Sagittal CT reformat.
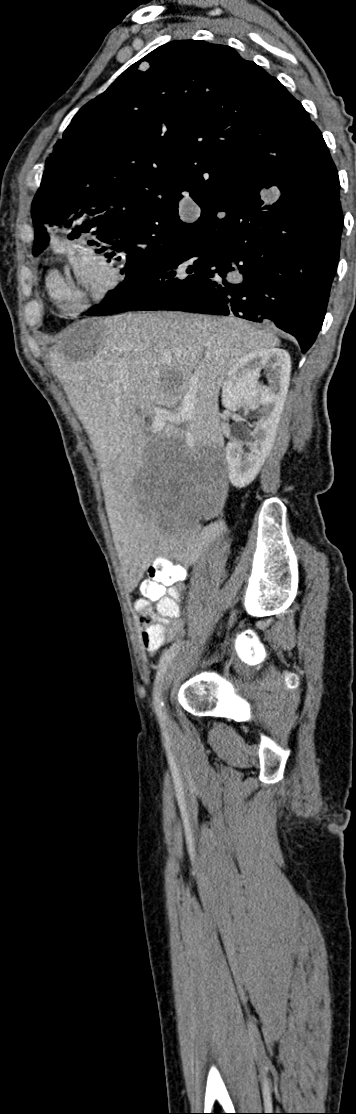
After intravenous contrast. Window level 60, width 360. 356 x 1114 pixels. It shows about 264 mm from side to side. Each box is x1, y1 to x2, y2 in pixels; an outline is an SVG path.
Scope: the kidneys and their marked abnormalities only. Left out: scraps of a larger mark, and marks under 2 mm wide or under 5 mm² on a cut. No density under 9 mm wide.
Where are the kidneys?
Right kidney tissue: x1=221 y1=347 x2=293 y2=490.
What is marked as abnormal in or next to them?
The right kidney shows no marked lesion here.